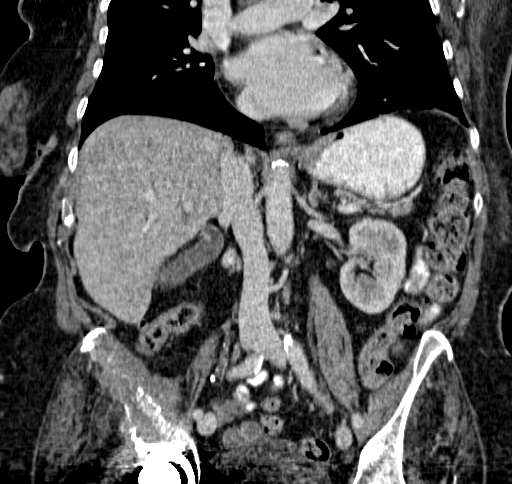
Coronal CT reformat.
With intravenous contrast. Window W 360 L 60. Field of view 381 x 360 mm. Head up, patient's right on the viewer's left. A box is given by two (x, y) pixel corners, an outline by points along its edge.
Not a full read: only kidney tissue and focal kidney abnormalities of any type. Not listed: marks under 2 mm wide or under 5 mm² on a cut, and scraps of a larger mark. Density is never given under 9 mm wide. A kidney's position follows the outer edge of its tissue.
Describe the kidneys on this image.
No right kidney on this image. Left kidney (338, 216)-(408, 316).